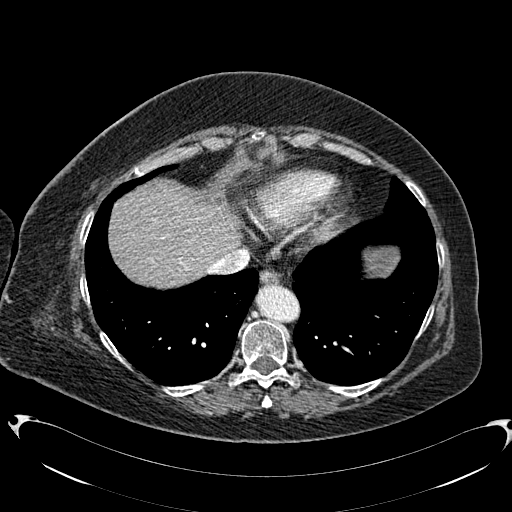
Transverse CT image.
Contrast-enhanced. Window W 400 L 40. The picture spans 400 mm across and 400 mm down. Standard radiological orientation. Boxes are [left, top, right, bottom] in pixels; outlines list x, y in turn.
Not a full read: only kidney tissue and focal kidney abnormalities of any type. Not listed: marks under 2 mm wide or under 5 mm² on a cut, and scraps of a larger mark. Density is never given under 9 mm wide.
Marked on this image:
The slice lies above the level of the kidneys, by roughly 7 cm; no kidney tissue is cut.